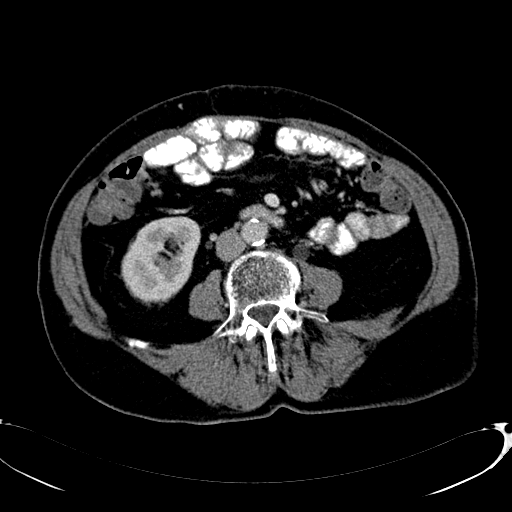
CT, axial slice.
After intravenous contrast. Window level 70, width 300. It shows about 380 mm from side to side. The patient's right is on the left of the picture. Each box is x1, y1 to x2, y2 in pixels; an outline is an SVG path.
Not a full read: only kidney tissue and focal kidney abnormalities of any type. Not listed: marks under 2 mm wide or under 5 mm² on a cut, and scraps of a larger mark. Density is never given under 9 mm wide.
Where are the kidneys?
Right kidney x1=121 y1=215 x2=202 y2=304. The left kidney ends at about this level.
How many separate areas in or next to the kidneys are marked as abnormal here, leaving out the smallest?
None.
No abnormality is recorded in the right kidney on this cut.